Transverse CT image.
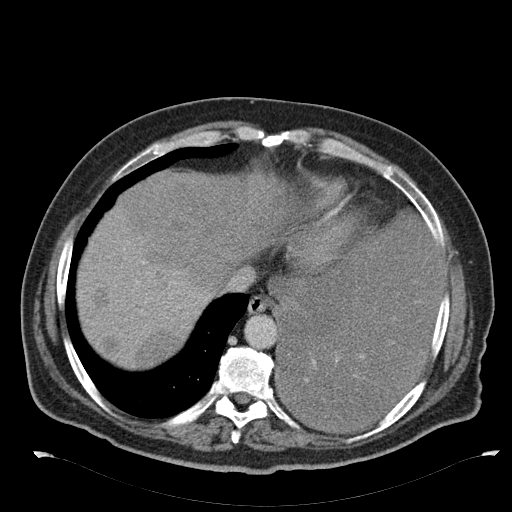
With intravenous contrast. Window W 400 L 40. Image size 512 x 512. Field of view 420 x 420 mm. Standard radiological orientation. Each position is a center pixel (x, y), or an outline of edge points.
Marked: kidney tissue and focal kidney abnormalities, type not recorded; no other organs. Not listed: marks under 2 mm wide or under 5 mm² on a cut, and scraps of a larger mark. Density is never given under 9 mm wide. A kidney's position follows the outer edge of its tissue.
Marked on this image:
The slice lies above the level of the kidneys, by roughly 9 cm; no kidney tissue is cut.